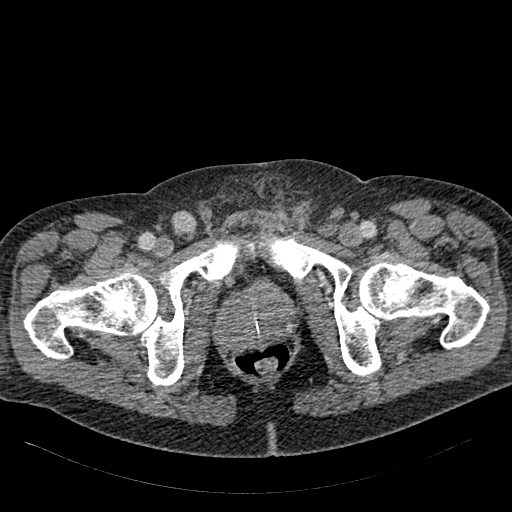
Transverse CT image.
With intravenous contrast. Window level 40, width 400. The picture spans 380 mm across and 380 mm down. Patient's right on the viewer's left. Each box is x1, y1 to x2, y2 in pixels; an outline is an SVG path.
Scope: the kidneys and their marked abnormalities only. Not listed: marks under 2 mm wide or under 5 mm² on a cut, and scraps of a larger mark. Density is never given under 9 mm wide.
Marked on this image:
No kidney is on this slice, which lies roughly 18 cm below the level of the kidneys.